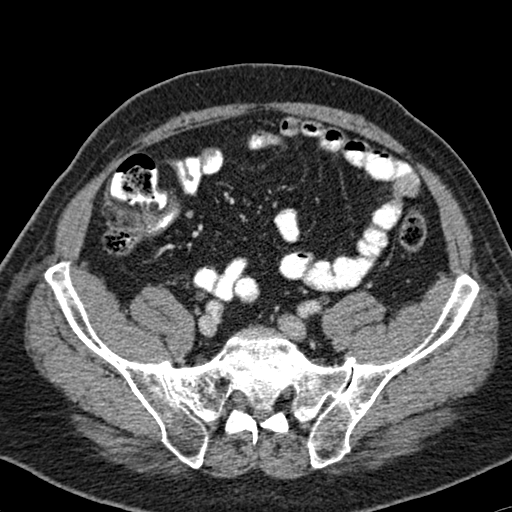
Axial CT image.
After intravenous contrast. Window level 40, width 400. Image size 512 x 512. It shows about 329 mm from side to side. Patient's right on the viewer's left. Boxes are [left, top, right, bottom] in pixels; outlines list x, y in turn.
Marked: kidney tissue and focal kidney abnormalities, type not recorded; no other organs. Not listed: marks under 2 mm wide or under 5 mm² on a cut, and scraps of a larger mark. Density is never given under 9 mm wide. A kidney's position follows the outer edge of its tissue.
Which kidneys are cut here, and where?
This slice is about 6 cm below the level of the kidneys and shows no kidney.
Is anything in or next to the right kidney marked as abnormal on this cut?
No.
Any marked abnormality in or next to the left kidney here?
No.